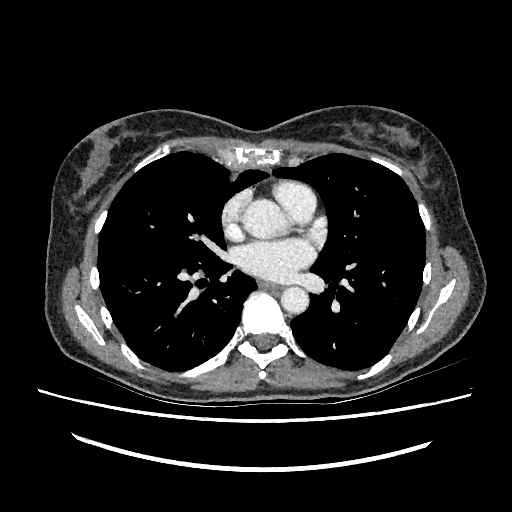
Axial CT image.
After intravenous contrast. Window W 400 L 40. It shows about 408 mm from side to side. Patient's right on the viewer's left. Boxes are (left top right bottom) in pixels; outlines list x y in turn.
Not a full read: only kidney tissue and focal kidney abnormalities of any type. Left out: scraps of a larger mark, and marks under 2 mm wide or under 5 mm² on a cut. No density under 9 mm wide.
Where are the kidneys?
This slice is roughly 12 cm above the level of the kidneys and shows no kidney.
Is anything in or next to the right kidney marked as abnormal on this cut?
No.
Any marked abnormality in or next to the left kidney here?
No.